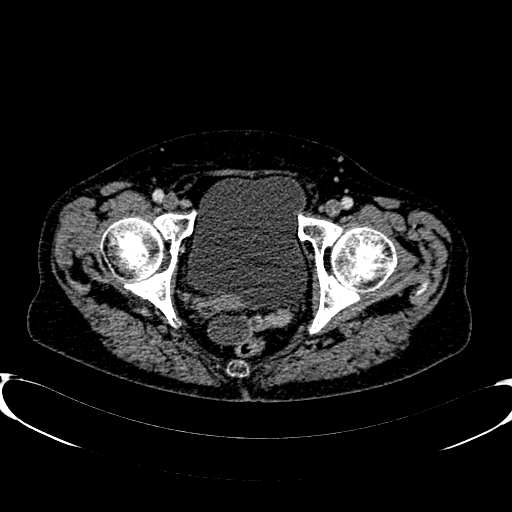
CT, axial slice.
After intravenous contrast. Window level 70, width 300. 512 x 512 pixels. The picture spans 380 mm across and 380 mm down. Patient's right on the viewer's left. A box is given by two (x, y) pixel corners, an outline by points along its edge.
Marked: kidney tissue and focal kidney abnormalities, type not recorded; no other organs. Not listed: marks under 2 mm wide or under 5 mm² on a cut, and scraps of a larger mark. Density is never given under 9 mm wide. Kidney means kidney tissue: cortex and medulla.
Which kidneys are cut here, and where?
No kidney is on this slice, which lies about 13 cm below the level of the kidney.
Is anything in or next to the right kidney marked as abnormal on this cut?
No.
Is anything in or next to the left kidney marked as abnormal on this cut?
No.